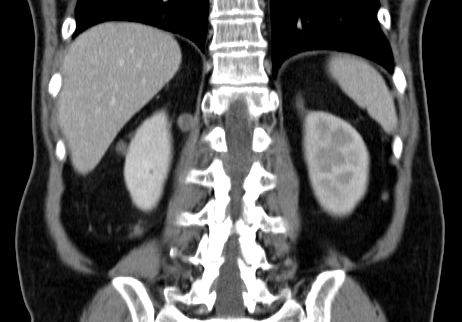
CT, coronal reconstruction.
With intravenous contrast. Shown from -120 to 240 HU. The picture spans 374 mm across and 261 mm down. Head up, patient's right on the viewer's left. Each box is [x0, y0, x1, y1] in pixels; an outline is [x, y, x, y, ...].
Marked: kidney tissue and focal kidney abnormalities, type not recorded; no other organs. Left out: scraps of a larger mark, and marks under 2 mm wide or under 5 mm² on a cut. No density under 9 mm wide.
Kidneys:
Right kidney tissue: outline [154, 115, 163, 115, 168, 124, 169, 135, 171, 139, 171, 162, 162, 188, 162, 192, 157, 203, 152, 209, 142, 209, 134, 201, 132, 197, 125, 178, 125, 169, 132, 139, 141, 126]. Left kidney tissue: outline [309, 111, 326, 111, 331, 115, 335, 115, 344, 120, 345, 122, 348, 122, 359, 133, 368, 150, 370, 158, 368, 189, 363, 199, 353, 212, 348, 216, 333, 216, 330, 213, 328, 213, 319, 204, 313, 191, 307, 170, 305, 153, 303, 150, 303, 120].
[{"finding": "focal abnormality", "kidney": "right", "notes": "under 5 mm on this cut", "location": "[148, 169, 154, 175]"}]
The left kidney shows no marked focal abnormality here.